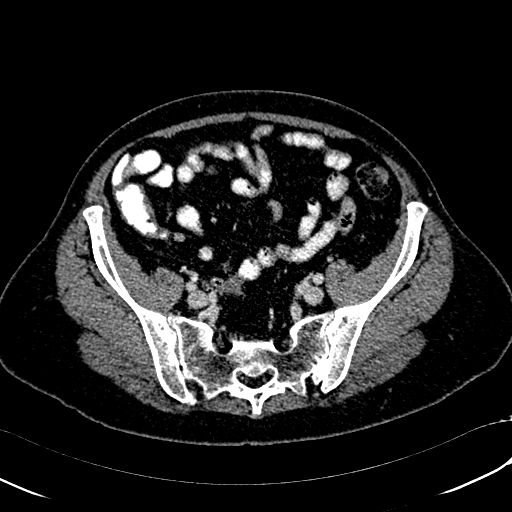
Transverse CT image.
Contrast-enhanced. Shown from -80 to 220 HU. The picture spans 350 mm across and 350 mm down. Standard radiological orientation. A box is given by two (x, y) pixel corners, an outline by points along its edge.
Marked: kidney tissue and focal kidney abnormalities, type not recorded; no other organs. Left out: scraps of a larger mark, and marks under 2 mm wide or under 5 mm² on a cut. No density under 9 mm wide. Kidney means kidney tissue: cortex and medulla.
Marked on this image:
No kidney is on this slice, which lies about 7 cm below the level of the kidneys.